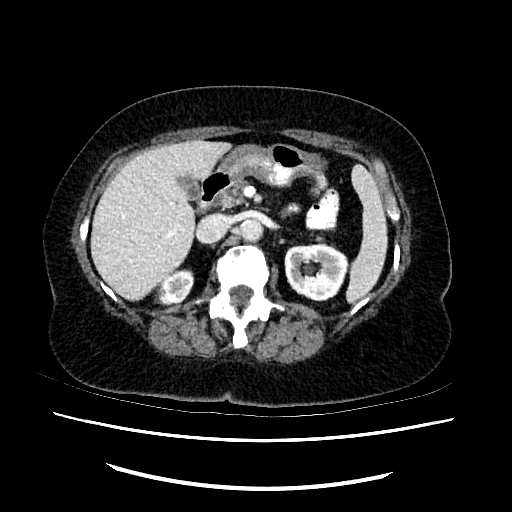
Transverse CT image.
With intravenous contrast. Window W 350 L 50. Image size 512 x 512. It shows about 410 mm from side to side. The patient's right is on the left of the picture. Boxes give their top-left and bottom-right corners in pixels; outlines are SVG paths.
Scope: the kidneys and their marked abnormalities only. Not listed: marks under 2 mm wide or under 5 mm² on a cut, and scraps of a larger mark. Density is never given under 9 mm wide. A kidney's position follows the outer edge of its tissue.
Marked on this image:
Right kidney tissue: x1=158 y1=269 x2=195 y2=307; the slice crosses its upper third. Left kidney x1=283 y1=243 x2=349 y2=303.
| Finding and side | Description | Size on this cut | Attenuation | Position |
|---|---|---|---|---|
| lesion, right kidney | posterolateral part | 0.7 x 0.6 cm | - | x1=153 y1=295 x2=161 y2=305 |
The left kidney shows no marked lesion here.